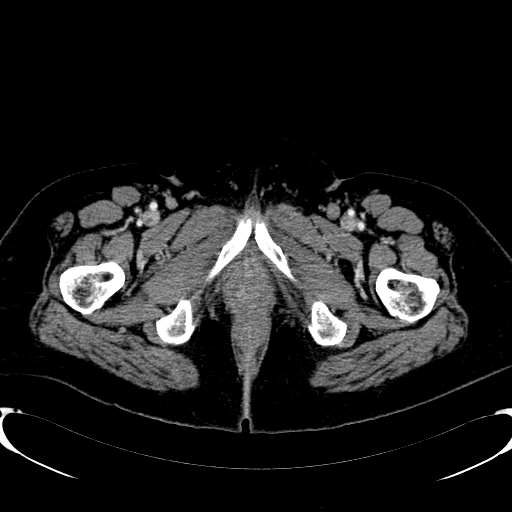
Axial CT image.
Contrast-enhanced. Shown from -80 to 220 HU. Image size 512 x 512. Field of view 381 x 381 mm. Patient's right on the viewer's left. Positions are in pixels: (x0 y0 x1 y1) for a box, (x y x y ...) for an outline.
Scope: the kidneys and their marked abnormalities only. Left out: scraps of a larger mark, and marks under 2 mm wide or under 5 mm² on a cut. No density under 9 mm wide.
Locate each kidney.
The slice lies below the level of the kidneys, by about 21 cm; no kidney tissue is cut.
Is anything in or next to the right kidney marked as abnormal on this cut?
No.
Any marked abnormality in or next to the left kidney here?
No.